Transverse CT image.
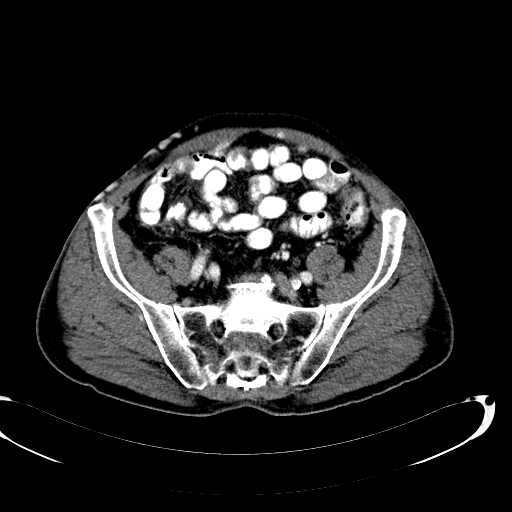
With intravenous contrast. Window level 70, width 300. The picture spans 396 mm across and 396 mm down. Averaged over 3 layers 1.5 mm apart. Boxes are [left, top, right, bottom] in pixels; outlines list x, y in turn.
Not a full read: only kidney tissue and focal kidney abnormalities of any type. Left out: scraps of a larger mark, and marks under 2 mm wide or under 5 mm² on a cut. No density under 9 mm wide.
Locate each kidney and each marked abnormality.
The slice lies below the level of the kidney, by about 8 cm; no kidney tissue is cut.